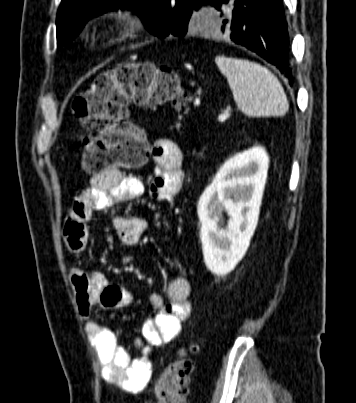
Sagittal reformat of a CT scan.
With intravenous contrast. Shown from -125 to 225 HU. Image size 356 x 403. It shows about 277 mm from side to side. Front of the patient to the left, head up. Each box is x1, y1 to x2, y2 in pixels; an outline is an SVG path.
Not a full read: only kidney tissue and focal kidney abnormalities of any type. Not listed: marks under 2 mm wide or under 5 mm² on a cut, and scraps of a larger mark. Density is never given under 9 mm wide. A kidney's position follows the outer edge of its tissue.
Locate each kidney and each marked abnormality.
Left kidney x1=195 y1=143 x2=272 y2=278.
No focal abnormality is marked in the left kidney on this image.